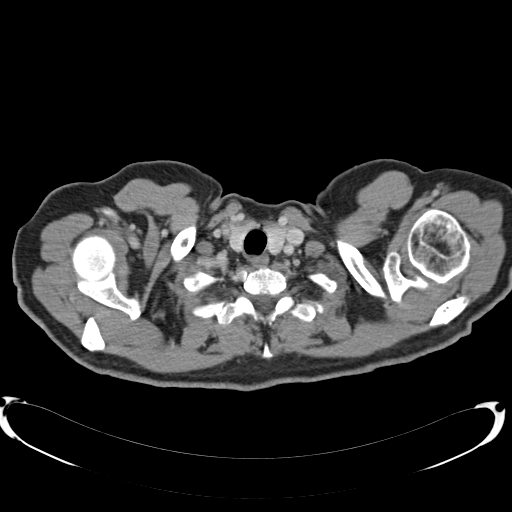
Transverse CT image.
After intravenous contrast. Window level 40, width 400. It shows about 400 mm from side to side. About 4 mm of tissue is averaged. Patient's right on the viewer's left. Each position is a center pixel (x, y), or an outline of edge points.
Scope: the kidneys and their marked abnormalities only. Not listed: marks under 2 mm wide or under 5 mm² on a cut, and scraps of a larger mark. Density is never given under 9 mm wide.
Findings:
This slice is roughly 24 cm above the level of the kidneys and shows no kidney.